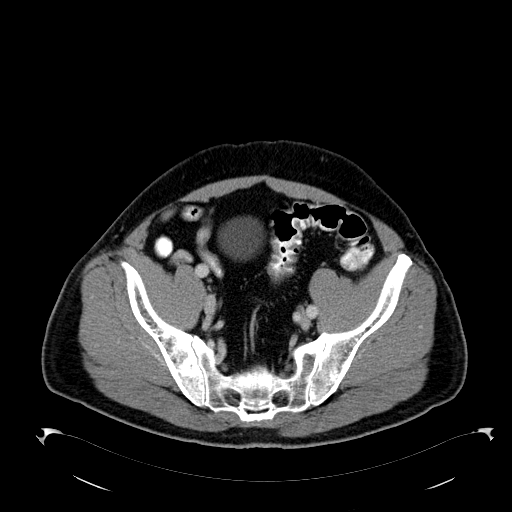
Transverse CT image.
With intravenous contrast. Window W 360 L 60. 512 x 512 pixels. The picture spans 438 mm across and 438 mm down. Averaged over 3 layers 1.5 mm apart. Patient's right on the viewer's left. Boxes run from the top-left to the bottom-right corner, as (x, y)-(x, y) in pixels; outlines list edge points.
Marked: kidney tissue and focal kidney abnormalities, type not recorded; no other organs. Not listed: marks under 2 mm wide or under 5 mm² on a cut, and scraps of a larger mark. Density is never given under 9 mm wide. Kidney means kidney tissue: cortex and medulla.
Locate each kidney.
No kidney is on this slice, which lies about 9 cm below the level of the kidneys.
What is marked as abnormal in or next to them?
None.